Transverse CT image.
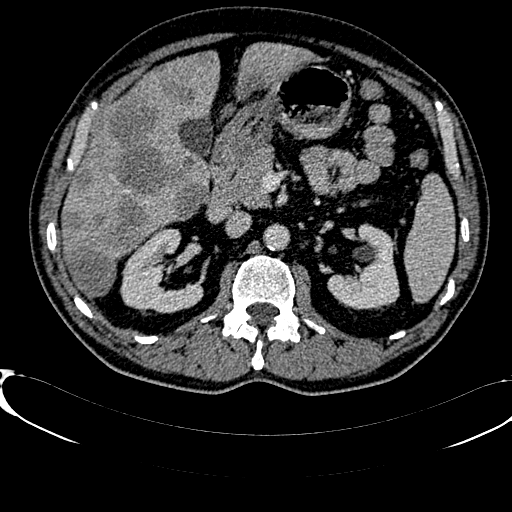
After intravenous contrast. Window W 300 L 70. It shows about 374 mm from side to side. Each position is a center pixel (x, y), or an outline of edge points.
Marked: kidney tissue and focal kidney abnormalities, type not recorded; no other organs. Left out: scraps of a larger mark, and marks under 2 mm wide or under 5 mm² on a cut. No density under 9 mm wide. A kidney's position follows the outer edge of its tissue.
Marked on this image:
Right kidney tissue: outline (164, 230) (177, 230) (179, 233) (179, 244) (174, 252) (167, 253) (163, 257) (162, 279) (159, 283) (160, 288) (166, 290) (167, 292) (167, 290) (184, 289) (186, 286) (191, 285) (192, 283) (199, 283) (203, 287) (203, 296) (193, 307) (171, 313) (162, 313) (154, 310) (143, 310) (130, 307) (126, 304) (125, 299) (122, 296) (123, 277) (125, 276) (125, 268) (127, 265) (127, 261) (141, 246) (143, 246) (146, 242) (150, 240) (153, 235) (161, 233); the slice crosses its interpolar region. Left kidney tissue: outline (364, 224) (375, 227) (376, 229) (385, 231) (392, 238) (393, 241) (394, 269) (396, 270) (397, 274) (400, 294) (393, 304) (386, 305) (385, 307) (370, 309) (357, 309) (348, 307) (347, 305) (342, 304) (339, 300) (337, 300) (330, 292) (329, 287) (327, 286) (329, 279) (333, 275) (337, 274) (342, 275) (345, 278) (359, 278) (364, 268) (370, 266) (374, 262) (375, 250) (367, 242) (360, 240) (359, 237) (359, 227), cut through its interpolar region.
- Area marked in the left renal sinus, at center (360, 251); lesion or part of the collecting system, not told apart; mean about 5 HU, near water density.
The right kidney shows no marked lesion here.